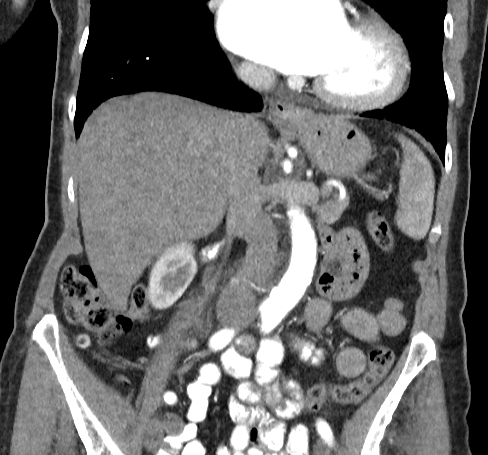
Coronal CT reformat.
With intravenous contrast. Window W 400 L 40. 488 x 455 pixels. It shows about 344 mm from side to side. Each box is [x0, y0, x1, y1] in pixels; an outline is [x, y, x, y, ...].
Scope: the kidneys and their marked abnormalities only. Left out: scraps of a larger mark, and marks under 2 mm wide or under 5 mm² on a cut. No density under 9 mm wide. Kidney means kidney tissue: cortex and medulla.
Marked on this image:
The right renal parenchyma is at [147, 243, 198, 310]. No left kidney on this image.
The right kidney shows no marked lesion here.